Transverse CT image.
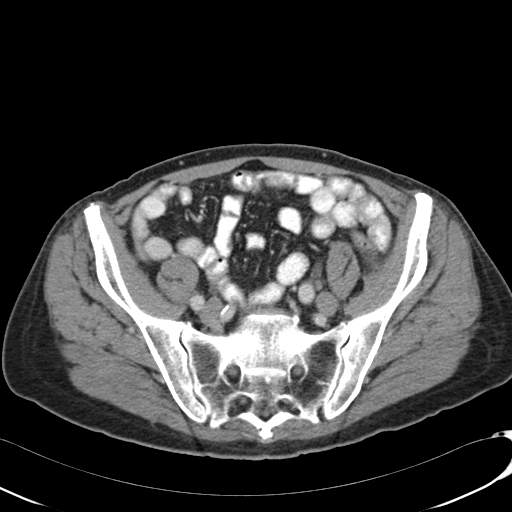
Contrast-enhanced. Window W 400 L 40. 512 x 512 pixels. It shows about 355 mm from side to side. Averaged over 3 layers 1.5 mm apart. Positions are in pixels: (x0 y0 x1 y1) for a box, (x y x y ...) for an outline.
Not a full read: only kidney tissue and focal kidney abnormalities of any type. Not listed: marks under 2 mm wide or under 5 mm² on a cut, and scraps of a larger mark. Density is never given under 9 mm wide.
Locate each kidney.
The slice lies below the level of the kidneys, by about 9 cm; no kidney tissue is cut.
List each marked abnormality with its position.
None.